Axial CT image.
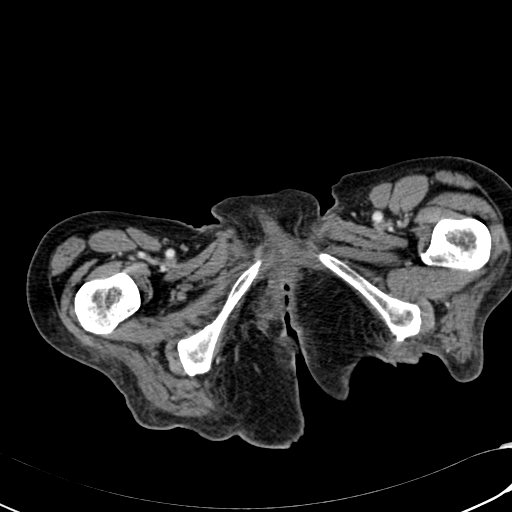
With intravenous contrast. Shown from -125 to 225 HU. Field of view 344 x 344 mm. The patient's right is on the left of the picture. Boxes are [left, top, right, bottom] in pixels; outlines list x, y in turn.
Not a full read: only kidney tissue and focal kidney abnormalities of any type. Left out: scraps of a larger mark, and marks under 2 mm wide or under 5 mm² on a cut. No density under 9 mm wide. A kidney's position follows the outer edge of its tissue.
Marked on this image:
The slice lies below the level of the kidneys, by about 21 cm; no kidney tissue is cut.